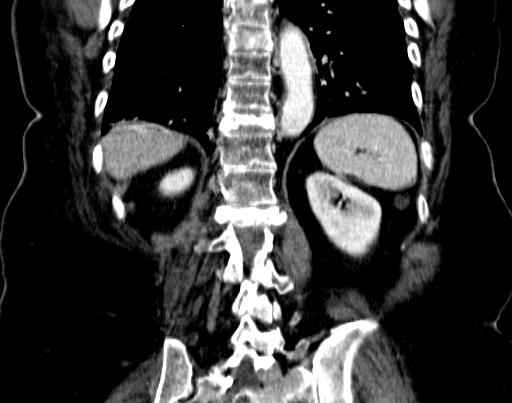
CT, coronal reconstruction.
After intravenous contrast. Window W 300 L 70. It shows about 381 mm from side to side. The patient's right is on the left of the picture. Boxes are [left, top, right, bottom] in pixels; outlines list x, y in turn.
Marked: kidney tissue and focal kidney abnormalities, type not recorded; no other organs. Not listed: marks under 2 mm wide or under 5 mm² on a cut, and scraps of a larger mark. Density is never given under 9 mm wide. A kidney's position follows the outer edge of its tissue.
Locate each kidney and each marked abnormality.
The right renal parenchyma is at [160, 167, 195, 196]. Left kidney tissue: [304, 169, 384, 257].
No focal abnormality is recorded in either kidney on this cut.